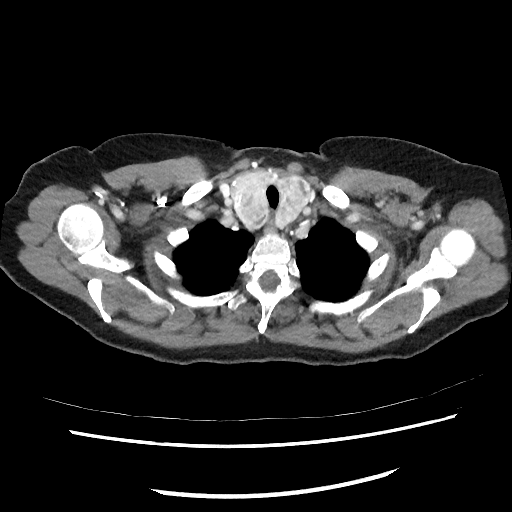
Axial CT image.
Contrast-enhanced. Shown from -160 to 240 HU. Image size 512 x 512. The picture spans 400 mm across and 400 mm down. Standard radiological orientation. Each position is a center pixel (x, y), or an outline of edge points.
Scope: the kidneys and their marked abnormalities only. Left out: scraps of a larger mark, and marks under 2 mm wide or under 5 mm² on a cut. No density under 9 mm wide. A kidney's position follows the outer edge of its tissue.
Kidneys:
This slice is about 23 cm above the level of the kidneys and shows no kidney.